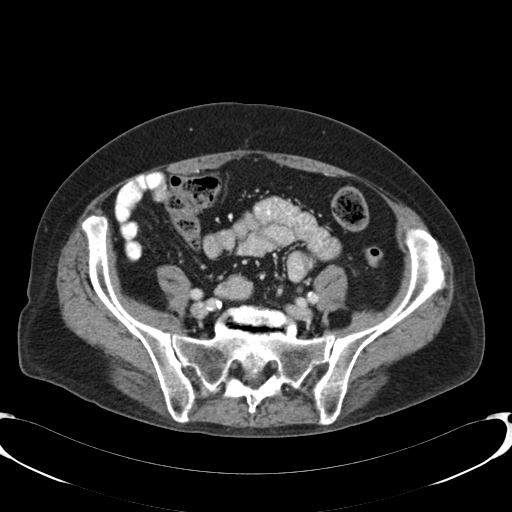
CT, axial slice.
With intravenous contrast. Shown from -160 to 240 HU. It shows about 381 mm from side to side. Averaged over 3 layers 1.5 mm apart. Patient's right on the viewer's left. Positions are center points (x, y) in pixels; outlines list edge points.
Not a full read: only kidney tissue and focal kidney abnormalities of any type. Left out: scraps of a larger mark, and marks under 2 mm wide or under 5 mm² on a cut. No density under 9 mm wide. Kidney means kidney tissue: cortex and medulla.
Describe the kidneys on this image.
The slice lies below the level of the kidney, by roughly 4 cm; no kidney tissue is cut.